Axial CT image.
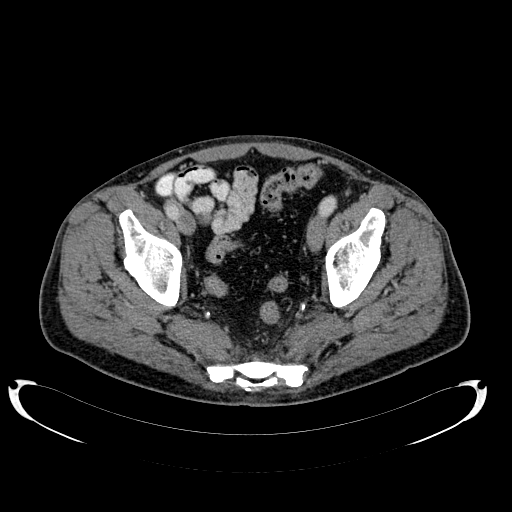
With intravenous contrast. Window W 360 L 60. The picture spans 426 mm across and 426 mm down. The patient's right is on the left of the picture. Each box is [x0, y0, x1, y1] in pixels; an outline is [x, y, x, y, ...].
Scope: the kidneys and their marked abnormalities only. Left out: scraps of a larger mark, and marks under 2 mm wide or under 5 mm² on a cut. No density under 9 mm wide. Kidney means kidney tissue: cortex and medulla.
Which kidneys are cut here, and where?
This slice is about 12 cm below the level of the kidneys and shows no kidney.
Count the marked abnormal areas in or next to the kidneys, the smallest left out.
None.